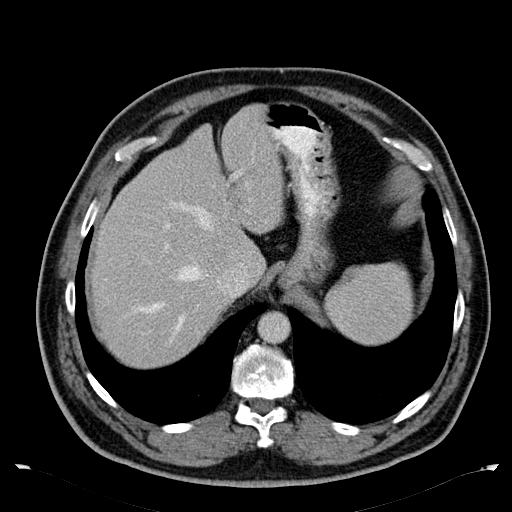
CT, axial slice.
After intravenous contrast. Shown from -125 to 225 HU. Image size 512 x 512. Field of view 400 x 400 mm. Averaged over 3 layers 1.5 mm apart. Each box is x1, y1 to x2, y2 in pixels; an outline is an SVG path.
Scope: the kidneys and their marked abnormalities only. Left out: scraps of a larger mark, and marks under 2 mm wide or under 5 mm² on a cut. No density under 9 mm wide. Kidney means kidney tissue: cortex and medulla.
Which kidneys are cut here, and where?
The slice lies above the level of the kidneys, by less than 3 cm; no kidney tissue is cut.
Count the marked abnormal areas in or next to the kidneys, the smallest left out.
None.